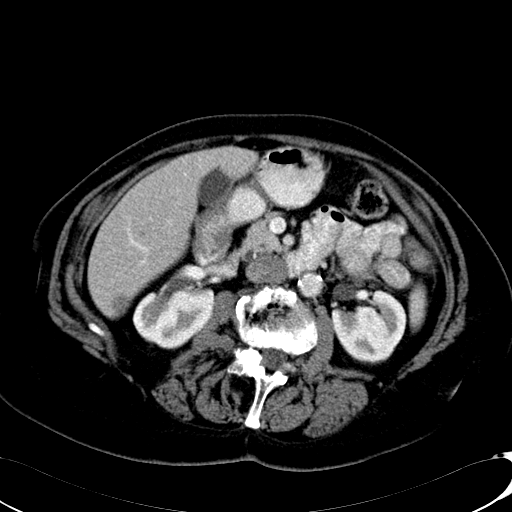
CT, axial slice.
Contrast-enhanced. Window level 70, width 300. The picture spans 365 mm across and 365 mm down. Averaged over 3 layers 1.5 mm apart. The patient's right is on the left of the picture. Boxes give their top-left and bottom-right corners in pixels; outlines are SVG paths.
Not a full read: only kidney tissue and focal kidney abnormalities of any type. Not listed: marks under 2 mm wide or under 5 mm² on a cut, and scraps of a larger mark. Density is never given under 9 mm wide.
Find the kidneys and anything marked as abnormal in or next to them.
Right kidney tissue: outline M184 289L200 291L212 290L213 313L208 324L201 331L193 335L185 344L175 349H166L158 344H153L152 342H149L146 339H144L139 334L133 323V316L139 303L142 301L144 297L148 296L150 293H157L158 295L167 297L169 300L177 290Z, at the level of its interpolar region. Left kidney tissue: outline M376 290H382L383 292L389 293L403 306L406 316V326L404 329L403 337L401 338L396 348L394 349L393 353L386 361L377 363L362 362L352 358L345 351L344 347L339 342L337 335L335 334L334 322L332 321V311L341 310L345 311L346 313H352L359 307L370 306L373 307L378 313H379V310L372 302L373 292H375Z, at the level of its interpolar region.
The left kidney shows no marked abnormality here.